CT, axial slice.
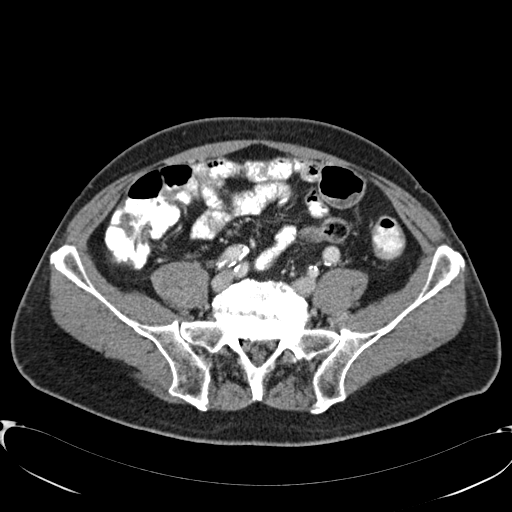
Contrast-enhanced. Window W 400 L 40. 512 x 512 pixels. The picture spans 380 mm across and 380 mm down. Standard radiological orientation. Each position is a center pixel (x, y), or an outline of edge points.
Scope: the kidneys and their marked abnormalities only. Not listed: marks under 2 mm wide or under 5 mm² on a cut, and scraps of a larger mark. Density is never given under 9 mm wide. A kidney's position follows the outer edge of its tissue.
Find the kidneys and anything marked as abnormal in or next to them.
No kidney is on this slice, which lies about 7 cm below the level of the kidney.